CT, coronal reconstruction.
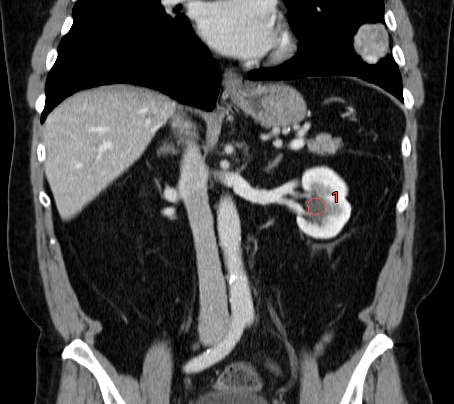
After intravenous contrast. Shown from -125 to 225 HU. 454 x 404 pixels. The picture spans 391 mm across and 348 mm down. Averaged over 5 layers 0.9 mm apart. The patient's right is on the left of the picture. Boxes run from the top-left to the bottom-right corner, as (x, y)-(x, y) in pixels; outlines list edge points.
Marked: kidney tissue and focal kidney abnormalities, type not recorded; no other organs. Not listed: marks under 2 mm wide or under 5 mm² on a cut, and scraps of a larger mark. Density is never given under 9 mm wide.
No right kidney on this image. Left kidney tissue: outline (318, 166) (326, 166) (332, 169) (346, 183) (346, 198) (351, 208) (347, 223) (343, 226) (341, 231) (337, 235) (330, 239) (314, 239) (309, 235) (306, 235) (300, 230) (297, 222) (298, 214) (302, 214) (308, 219) (310, 219) (311, 218) (307, 210) (316, 213) (322, 211) (326, 206) (326, 205) (319, 200) (314, 200) (317, 196) (312, 193) (307, 193) (302, 184) (302, 175) (305, 171).
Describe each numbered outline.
1. Focal lesion of the left kidney, medial part, 15 x 12 mm, average density 10 HU, near water density.